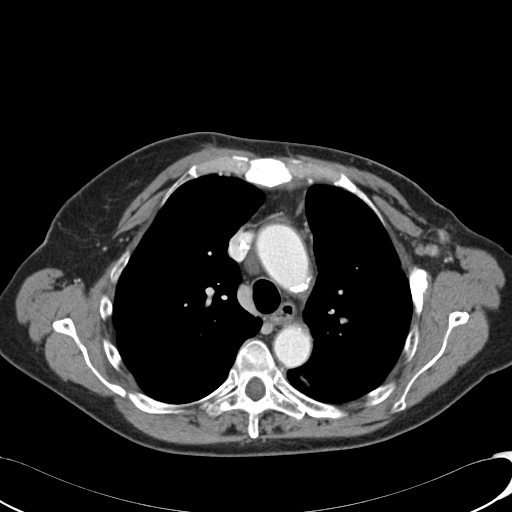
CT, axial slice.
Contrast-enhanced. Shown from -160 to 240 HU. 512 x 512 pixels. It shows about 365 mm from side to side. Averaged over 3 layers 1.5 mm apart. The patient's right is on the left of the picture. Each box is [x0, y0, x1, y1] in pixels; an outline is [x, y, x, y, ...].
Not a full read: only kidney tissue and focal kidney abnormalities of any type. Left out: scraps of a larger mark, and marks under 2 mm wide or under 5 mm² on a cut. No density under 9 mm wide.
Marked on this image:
The slice lies above the level of the kidneys, by roughly 16 cm; no kidney tissue is cut.